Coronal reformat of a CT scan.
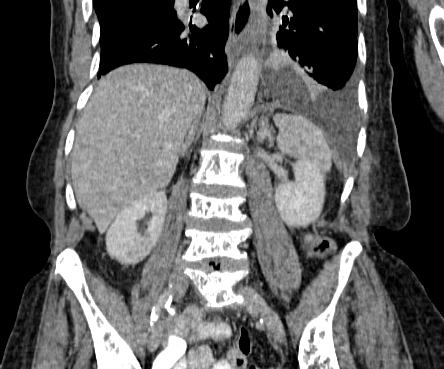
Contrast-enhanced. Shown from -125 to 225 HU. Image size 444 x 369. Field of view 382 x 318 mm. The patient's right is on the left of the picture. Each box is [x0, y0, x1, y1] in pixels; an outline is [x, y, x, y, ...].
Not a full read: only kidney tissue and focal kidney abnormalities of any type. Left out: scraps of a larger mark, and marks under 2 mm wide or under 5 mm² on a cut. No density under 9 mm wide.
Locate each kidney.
Right kidney [103, 190, 170, 267]. Left kidney [273, 158, 328, 230].
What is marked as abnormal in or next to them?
No focal abnormality is marked in either kidney on this image.